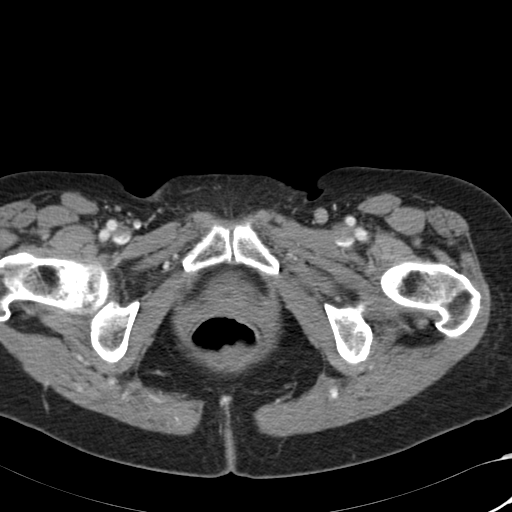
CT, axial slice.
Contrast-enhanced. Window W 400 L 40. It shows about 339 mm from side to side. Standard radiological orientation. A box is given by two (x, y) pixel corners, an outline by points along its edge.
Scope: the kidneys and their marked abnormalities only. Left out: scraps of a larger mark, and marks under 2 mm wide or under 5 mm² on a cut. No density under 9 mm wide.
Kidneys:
No kidney is on this slice, which lies roughly 19 cm below the level of the kidney.